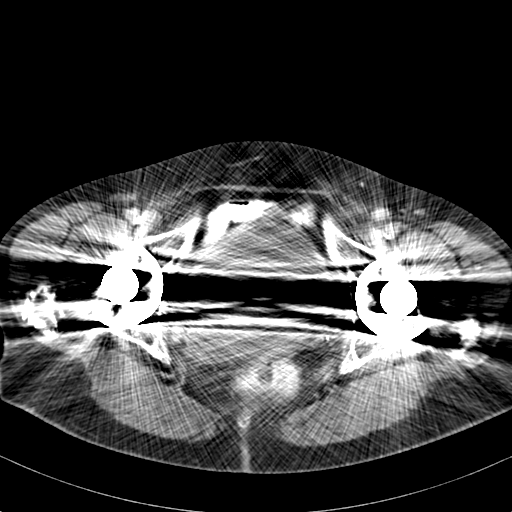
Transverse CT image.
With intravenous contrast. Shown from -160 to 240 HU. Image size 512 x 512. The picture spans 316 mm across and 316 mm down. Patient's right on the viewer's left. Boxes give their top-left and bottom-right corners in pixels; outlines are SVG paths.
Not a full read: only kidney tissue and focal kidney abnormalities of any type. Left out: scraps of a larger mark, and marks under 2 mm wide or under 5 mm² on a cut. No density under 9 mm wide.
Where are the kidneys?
This slice is about 17 cm below the level of the kidneys and shows no kidney.
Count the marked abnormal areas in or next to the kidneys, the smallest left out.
None.